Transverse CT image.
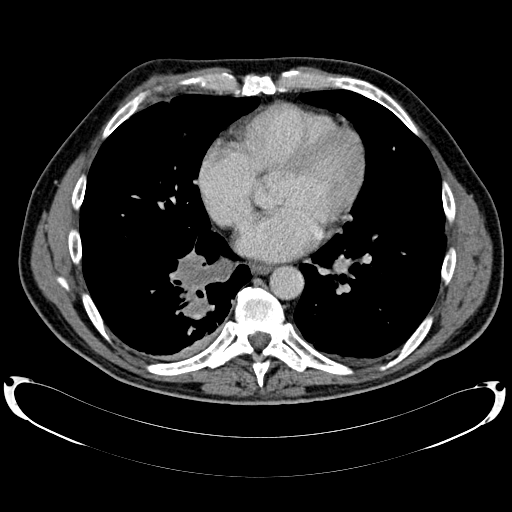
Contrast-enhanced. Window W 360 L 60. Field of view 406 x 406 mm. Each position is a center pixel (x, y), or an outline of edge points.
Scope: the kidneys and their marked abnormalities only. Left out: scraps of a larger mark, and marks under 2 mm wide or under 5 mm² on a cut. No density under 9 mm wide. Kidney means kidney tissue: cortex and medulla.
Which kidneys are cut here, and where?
The slice lies above the level of the kidneys, by about 10 cm; no kidney tissue is cut.
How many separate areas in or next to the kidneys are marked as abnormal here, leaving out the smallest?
None.